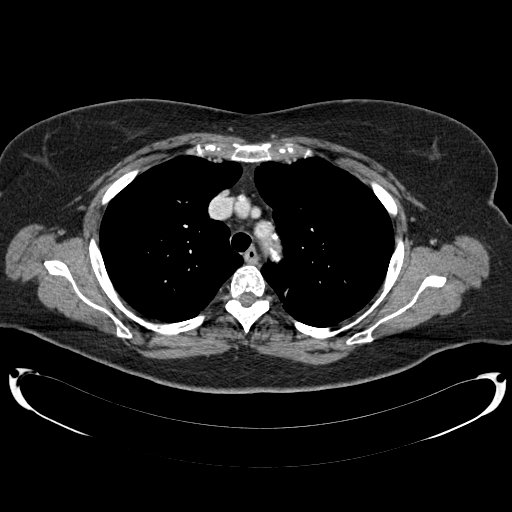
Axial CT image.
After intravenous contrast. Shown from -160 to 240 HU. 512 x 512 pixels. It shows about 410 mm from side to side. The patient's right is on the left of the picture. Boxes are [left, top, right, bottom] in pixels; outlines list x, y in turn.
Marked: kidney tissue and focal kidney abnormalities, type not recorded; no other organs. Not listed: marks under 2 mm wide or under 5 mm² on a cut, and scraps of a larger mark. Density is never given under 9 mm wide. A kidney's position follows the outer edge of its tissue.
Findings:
No kidney is on this slice, which lies about 26 cm above the level of the kidney.